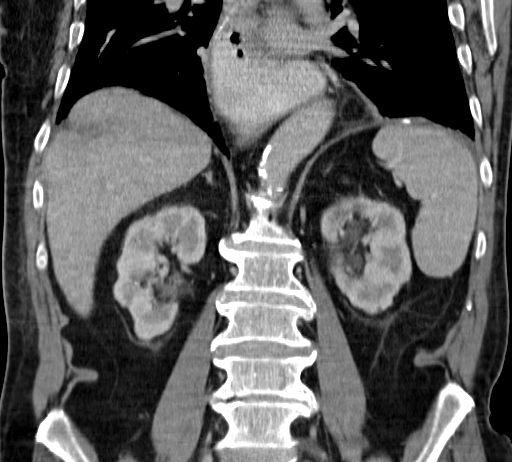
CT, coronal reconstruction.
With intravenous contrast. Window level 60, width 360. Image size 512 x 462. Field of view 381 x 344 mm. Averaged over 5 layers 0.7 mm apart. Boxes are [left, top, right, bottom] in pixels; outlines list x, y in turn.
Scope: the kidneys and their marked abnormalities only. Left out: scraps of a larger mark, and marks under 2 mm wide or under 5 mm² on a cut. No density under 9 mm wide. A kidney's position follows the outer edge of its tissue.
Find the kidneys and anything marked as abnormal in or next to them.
The right renal parenchyma is at [112, 203, 208, 343]. The left renal parenchyma is at [318, 195, 414, 317].
The left kidney has a focal lesion of 6 x 4 mm, medial part, at [320, 239, 328, 250]. Focal lesion of the left kidney, lower pole, 6 x 6 mm, at [375, 305, 386, 316].